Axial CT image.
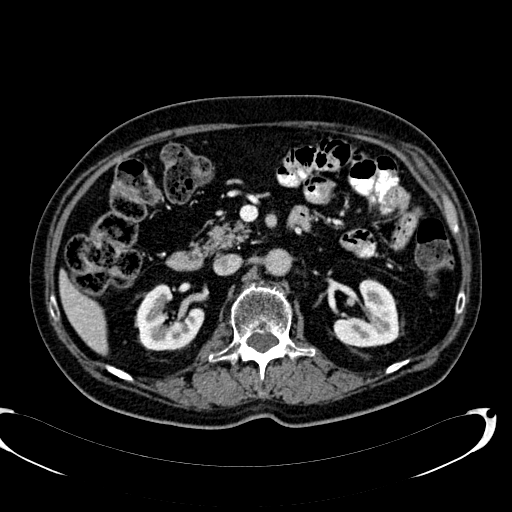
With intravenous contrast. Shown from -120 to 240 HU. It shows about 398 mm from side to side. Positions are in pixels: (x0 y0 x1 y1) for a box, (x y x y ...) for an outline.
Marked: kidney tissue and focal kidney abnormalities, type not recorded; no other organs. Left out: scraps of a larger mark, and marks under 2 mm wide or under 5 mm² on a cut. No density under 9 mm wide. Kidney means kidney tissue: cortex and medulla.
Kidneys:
Right kidney tissue: (133 283 206 352). Left kidney (332 278 401 349), cut through its interpolar region.
No focal abnormality is marked in either kidney on this image.